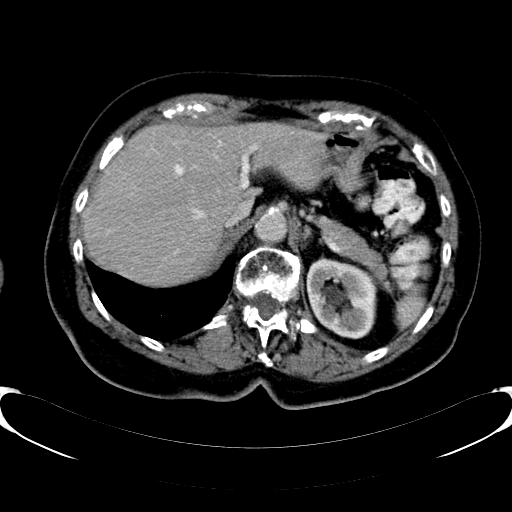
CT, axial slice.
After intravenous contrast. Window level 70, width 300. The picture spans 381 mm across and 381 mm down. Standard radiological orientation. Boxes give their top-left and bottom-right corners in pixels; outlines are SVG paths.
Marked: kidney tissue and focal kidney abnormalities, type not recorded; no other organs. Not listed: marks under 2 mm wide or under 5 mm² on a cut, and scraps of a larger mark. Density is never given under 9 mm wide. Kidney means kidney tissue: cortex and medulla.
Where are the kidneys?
No right kidney on this image. Left kidney tissue: x1=304 y1=257 x2=378 y2=341, at the level of its upper pole.
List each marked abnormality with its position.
No focal abnormality is marked in the left kidney on this image.